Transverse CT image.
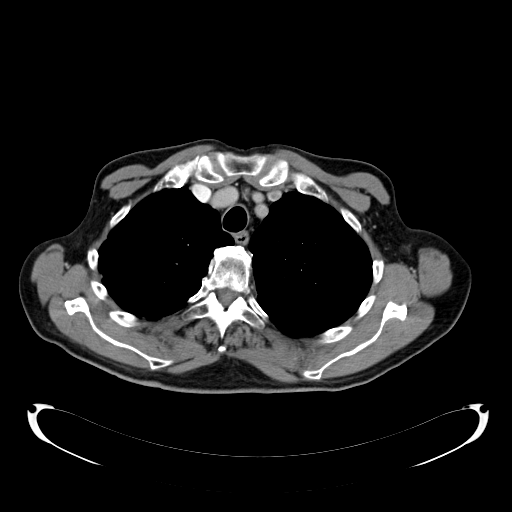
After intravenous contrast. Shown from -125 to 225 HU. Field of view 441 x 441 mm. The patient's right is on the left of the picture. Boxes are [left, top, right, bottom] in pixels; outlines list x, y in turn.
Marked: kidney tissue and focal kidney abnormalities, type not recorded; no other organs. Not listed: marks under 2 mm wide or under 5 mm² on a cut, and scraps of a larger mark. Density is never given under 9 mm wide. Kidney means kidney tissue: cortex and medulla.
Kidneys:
This slice is about 21 cm above the level of the kidneys and shows no kidney.